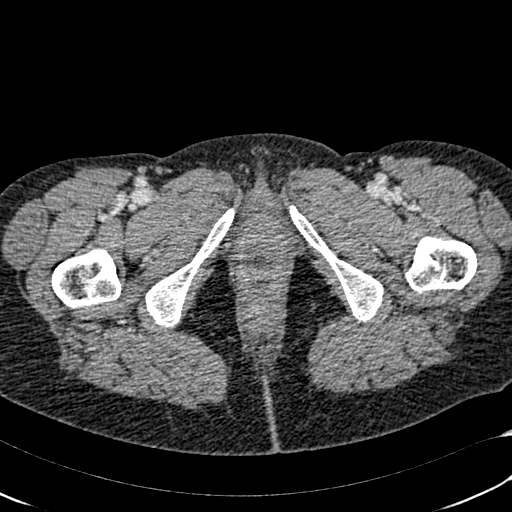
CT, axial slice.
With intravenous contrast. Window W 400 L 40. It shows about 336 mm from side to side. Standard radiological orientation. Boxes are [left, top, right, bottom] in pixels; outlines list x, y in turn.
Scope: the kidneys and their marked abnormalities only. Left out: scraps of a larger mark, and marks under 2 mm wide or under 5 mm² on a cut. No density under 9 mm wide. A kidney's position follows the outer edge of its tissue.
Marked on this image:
This slice is about 20 cm below the level of the kidneys and shows no kidney.